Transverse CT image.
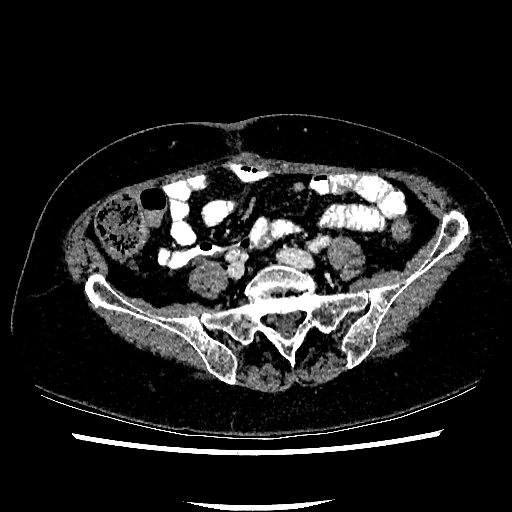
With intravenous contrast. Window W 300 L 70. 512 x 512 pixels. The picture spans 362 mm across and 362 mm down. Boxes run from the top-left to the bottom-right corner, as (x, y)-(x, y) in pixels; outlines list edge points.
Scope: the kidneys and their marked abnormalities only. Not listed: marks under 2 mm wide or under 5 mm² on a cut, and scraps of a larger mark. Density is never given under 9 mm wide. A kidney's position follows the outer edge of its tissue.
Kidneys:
This slice is about 5 cm below the level of the kidneys and shows no kidney.